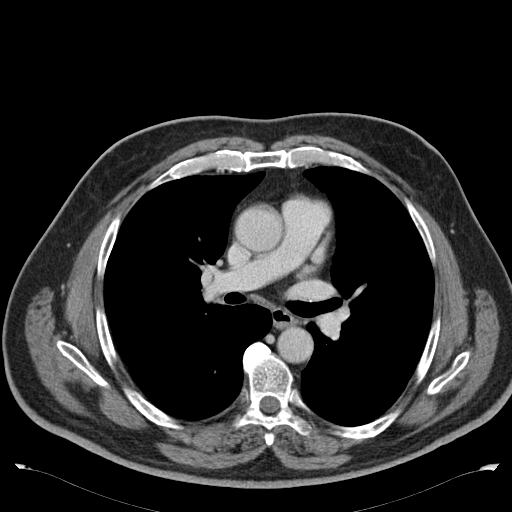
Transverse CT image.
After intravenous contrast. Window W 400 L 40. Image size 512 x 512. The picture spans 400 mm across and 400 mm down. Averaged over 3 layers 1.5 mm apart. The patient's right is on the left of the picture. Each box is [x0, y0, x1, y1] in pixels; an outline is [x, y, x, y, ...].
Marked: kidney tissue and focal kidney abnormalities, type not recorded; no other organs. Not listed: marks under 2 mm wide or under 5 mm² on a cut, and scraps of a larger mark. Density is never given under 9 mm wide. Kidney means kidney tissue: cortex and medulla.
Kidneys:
This slice is roughly 15 cm above the level of the kidneys and shows no kidney.